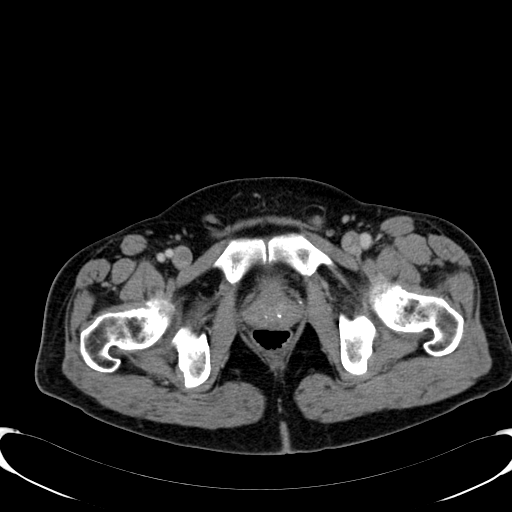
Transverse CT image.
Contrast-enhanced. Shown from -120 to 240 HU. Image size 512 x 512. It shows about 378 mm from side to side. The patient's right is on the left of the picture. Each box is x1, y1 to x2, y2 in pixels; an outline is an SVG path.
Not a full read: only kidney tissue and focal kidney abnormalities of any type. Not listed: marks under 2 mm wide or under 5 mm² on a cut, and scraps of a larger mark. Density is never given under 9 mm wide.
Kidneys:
The slice lies below the level of the kidney, by about 17 cm; no kidney tissue is cut.